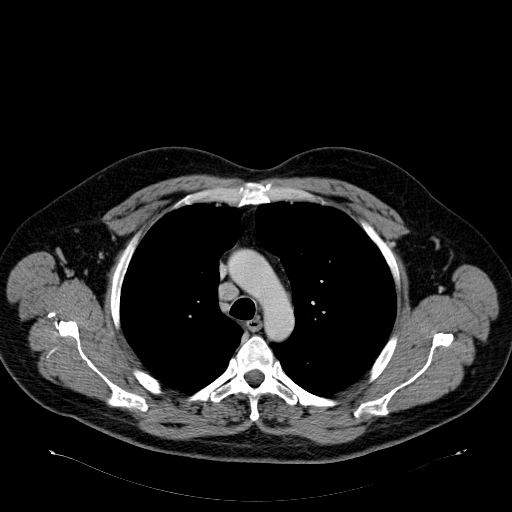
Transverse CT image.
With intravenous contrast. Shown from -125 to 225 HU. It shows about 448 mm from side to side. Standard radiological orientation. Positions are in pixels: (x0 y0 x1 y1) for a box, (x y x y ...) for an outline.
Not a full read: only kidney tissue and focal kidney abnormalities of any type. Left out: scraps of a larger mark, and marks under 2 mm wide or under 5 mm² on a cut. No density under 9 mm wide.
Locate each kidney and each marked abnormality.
This slice is about 21 cm above the level of the kidneys and shows no kidney.